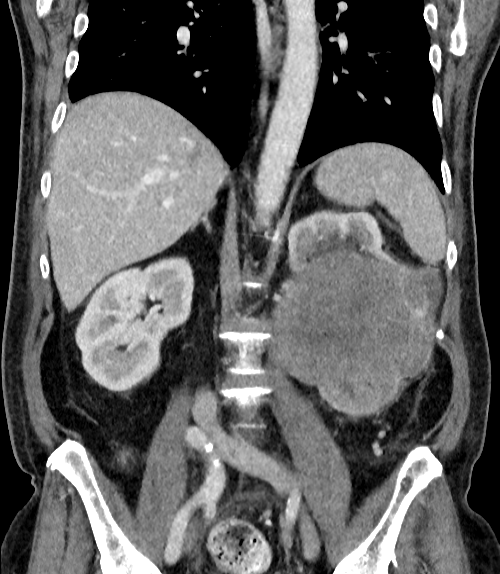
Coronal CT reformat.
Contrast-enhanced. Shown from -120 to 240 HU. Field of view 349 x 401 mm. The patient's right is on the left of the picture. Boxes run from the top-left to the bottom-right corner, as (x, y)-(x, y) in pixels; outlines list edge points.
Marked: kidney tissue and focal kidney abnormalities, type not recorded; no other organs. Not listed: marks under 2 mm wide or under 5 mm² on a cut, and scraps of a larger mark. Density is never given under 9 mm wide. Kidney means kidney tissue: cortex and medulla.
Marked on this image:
Right kidney (74, 256)-(196, 394). Left kidney tissue: outline (323, 210) (335, 211) (338, 213) (369, 213) (376, 219) (380, 227) (384, 249) (397, 262) (392, 263) (382, 259) (370, 258) (356, 253) (342, 253) (319, 257) (316, 260) (316, 263) (304, 265) (296, 270) (295, 277) (290, 277) (289, 276) (293, 268) (290, 261) (289, 246) (289, 237) (291, 230) (294, 224) (299, 220).
The left kidney has an abnormality of 130 x 115 mm, outline (339, 253) (358, 253) (371, 258) (384, 259) (393, 263) (403, 264) (411, 267) (430, 268) (441, 275) (444, 283) (444, 289) (438, 297) (438, 304) (434, 308) (435, 330) (433, 361) (418, 376) (410, 377) (405, 380) (407, 383) (402, 384) (399, 387) (401, 394) (396, 399) (388, 402) (382, 408) (371, 415) (355, 416) (338, 409) (330, 403) (317, 389) (293, 377) (281, 366) (274, 357) (274, 344) (272, 341) (275, 336) (273, 332) (275, 330) (273, 328) (274, 315) (283, 294) (281, 290) (284, 280) (287, 278) (294, 277) (296, 275) (296, 269) (304, 264) (316, 263) (316, 258) (318, 257) (334, 255); attenuation near 60 HU.